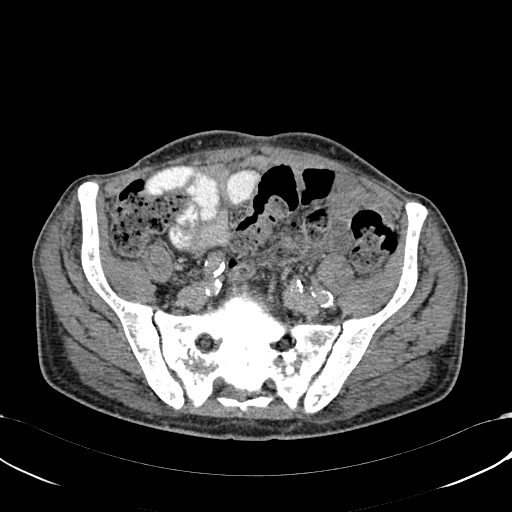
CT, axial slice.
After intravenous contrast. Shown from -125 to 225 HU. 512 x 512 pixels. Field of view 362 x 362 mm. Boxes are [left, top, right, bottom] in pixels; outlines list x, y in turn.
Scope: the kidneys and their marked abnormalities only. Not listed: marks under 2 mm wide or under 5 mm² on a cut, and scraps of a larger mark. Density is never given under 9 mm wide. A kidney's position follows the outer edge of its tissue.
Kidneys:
This slice is about 7 cm below the level of the kidneys and shows no kidney.